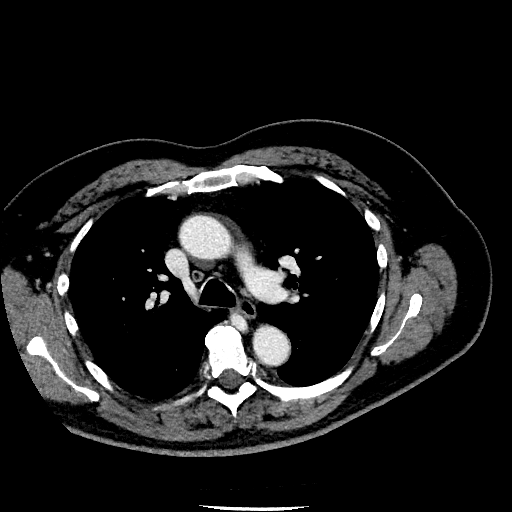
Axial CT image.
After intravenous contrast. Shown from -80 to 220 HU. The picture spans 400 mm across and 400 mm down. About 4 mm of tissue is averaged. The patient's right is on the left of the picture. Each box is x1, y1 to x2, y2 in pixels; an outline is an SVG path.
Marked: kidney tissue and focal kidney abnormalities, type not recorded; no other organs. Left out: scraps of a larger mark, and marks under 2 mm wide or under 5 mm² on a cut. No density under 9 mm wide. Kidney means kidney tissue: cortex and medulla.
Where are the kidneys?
No kidney is on this slice, which lies about 15 cm above the level of the kidney.
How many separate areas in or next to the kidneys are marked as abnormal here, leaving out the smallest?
None.